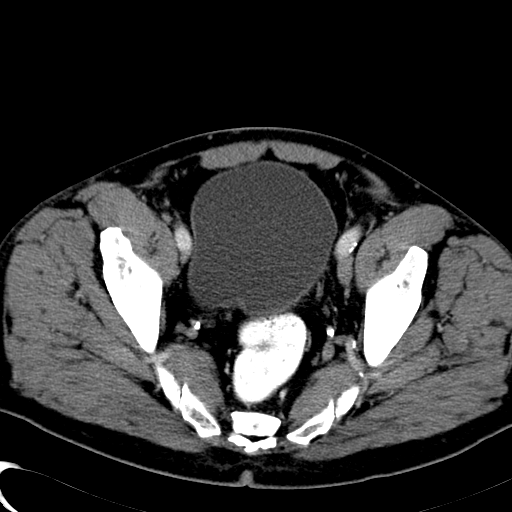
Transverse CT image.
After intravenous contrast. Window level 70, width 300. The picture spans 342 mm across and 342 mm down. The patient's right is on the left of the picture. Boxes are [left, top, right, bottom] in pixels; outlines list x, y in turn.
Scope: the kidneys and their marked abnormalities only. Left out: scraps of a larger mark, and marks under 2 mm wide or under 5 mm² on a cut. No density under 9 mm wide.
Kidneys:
This slice is about 11 cm below the level of the kidneys and shows no kidney.